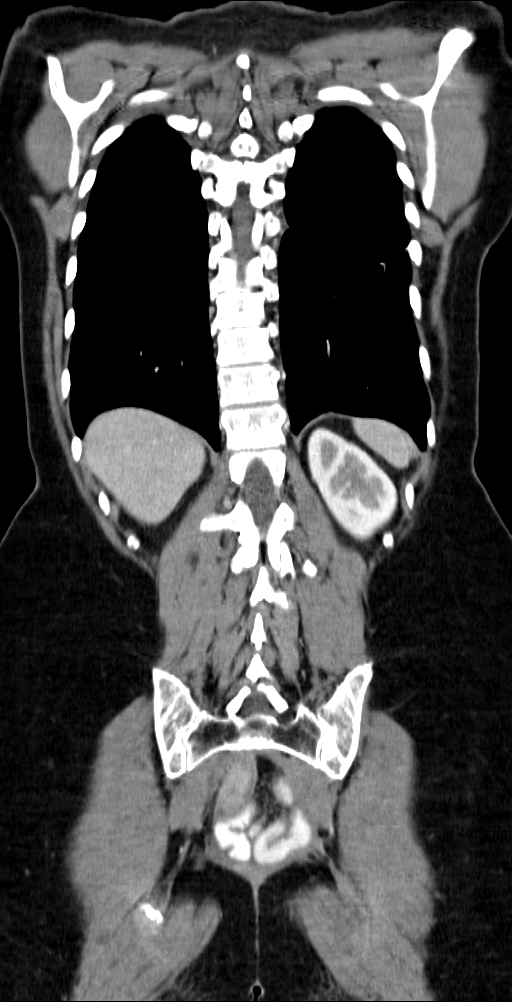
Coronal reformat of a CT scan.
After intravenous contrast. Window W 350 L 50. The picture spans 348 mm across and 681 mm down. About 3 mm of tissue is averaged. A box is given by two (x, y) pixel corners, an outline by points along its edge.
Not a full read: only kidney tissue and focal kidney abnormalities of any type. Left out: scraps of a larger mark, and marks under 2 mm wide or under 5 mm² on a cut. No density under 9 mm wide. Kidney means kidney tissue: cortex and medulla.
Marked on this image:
The right kidney is not seen on this cut. Left kidney tissue: (306, 426)-(398, 541).
The left kidney shows no marked lesion here.